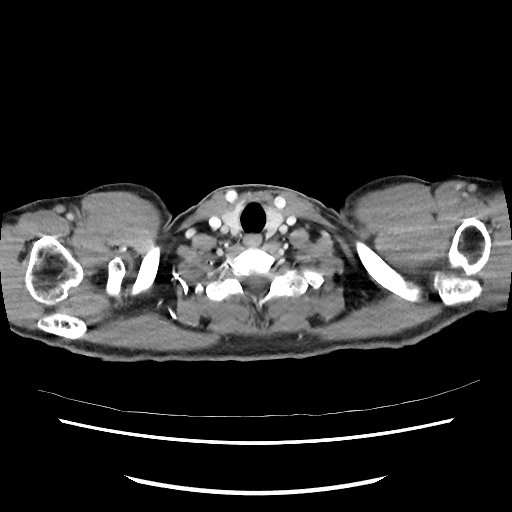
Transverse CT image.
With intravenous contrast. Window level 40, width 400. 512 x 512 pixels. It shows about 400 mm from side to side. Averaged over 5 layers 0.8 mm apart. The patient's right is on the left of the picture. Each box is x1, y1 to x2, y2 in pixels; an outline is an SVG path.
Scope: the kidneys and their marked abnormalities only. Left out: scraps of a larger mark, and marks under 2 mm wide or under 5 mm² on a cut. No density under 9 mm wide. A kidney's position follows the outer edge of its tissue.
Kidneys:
The slice lies above the level of the kidneys, by roughly 30 cm; no kidney tissue is cut.